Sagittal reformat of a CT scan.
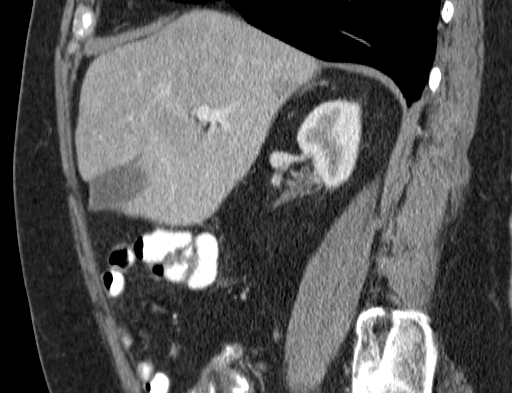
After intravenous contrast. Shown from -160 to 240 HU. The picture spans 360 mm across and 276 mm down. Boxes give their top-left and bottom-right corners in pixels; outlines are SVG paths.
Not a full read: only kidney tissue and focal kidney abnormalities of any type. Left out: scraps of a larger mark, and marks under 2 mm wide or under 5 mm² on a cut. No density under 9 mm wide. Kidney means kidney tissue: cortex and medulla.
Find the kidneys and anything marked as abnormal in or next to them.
Right kidney tissue: x1=295 y1=98 x2=362 y2=189.